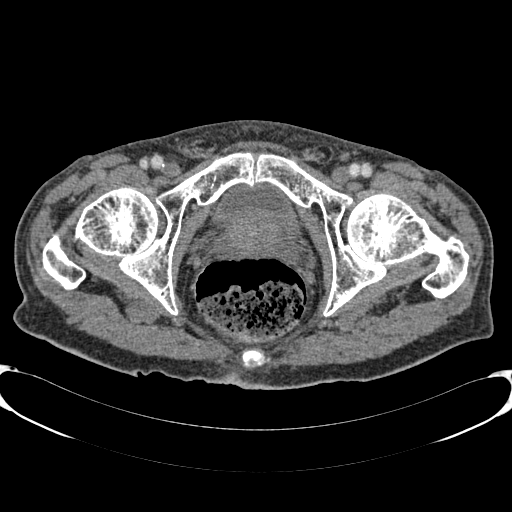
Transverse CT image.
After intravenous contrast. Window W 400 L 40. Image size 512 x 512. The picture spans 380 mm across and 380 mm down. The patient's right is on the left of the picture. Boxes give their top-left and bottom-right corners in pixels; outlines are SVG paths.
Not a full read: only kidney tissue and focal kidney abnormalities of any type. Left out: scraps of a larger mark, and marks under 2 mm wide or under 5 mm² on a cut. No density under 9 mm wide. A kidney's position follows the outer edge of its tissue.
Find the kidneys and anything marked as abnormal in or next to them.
The slice lies below the level of the kidneys, by about 21 cm; no kidney tissue is cut.